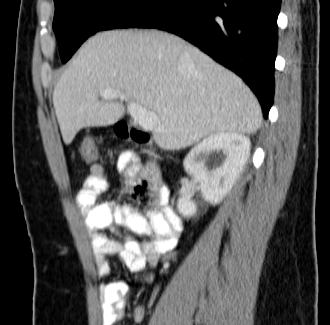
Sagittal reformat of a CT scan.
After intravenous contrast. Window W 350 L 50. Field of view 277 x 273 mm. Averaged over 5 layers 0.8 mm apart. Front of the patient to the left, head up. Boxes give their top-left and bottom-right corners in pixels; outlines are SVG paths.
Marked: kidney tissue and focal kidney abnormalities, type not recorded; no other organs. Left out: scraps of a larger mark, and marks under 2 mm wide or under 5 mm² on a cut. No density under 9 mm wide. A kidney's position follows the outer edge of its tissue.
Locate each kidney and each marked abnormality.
Right kidney tissue: outline M221 132L239 133L251 144L250 155L246 162L244 171L237 182L235 188L218 205L213 206L205 203L197 193L194 197V200L197 204V213L192 218H183L179 212V202L182 197L186 199L190 194L188 189V173L184 167V161L188 153L196 146L210 137Z.
No abnormality is recorded in the right kidney on this cut.